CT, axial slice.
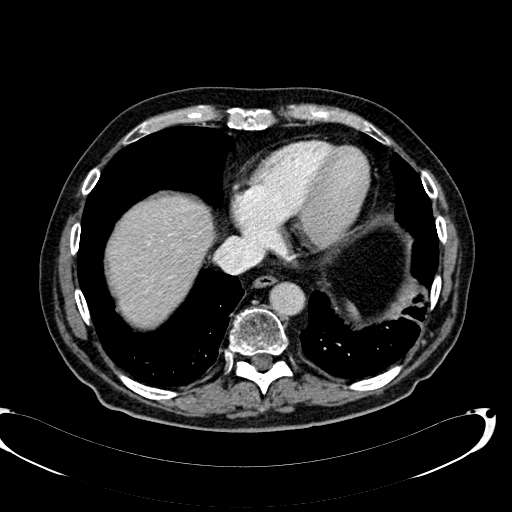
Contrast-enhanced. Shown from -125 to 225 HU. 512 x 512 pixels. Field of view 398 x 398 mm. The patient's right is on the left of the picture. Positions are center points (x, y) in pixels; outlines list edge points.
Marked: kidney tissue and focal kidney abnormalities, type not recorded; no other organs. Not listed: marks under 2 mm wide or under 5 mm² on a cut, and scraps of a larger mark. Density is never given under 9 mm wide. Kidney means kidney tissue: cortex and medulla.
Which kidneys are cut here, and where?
No kidney is on this slice, which lies roughly 7 cm above the level of the kidneys.
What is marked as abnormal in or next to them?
None.